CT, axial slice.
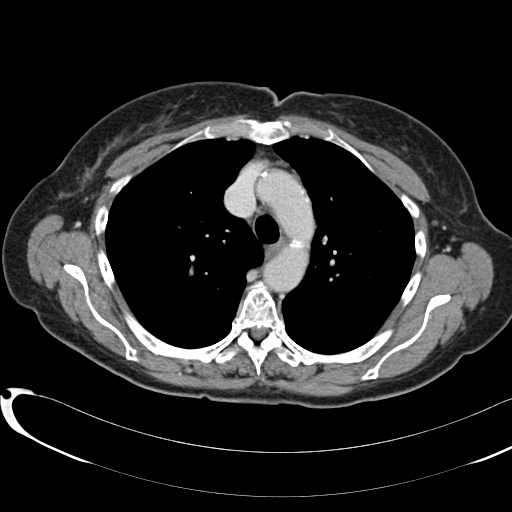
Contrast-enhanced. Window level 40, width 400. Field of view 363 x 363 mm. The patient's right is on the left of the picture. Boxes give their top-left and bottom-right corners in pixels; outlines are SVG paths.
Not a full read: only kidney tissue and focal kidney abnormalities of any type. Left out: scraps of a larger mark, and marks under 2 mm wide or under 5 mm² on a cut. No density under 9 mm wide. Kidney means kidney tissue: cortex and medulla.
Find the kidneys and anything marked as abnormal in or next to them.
This slice is about 18 cm above the level of the kidneys and shows no kidney.